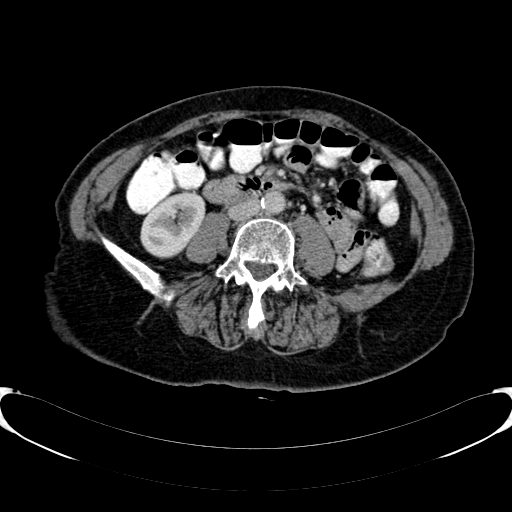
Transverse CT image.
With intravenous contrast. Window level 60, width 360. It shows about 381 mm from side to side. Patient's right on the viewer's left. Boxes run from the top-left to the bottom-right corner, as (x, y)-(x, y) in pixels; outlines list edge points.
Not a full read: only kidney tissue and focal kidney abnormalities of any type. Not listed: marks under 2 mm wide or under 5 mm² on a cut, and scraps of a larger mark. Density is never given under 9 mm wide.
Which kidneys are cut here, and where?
Right kidney tissue: (139, 190)-(206, 260), at the level of its lower third. The left kidney is not seen on this cut.
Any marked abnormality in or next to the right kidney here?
No. The right kidney shows no marked focal lesion here.
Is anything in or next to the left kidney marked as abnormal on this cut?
No.